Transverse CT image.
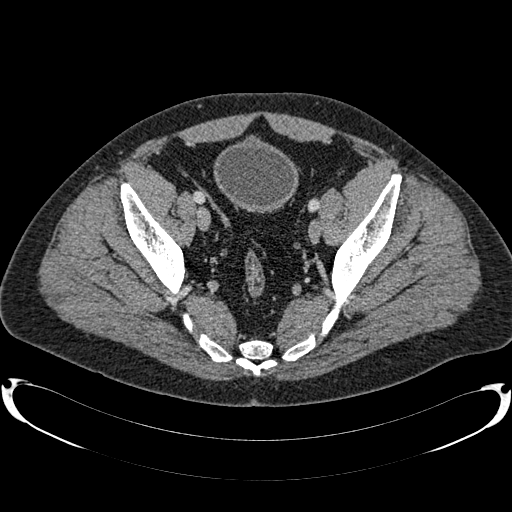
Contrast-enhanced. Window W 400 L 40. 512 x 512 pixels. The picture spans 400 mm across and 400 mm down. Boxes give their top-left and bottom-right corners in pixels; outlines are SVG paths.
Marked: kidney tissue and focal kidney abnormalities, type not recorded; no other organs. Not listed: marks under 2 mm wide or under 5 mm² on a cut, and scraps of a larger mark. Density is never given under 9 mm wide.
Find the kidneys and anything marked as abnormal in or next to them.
The slice lies below the level of the kidneys, by roughly 14 cm; no kidney tissue is cut.